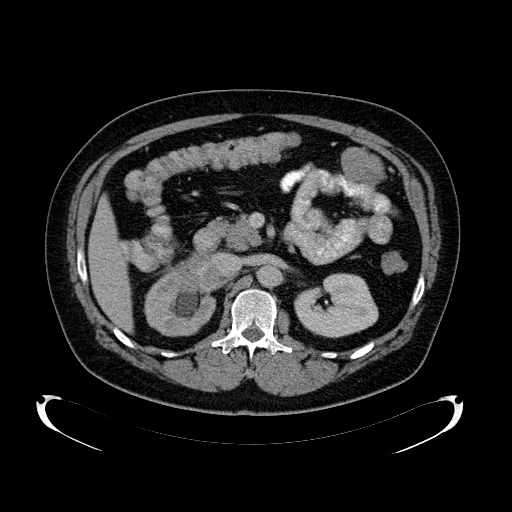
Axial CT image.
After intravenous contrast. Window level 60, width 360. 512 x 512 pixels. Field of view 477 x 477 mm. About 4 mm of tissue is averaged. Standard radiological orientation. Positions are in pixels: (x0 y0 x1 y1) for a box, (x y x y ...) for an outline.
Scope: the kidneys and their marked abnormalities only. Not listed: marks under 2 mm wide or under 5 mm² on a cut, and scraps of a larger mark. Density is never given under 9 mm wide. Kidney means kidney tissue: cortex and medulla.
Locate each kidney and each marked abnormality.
Right kidney tissue: in two parts, outline (177 266 182 267 184 271 188 271 191 279 188 280 190 281 185 290 180 290 171 304 170 310 176 317 188 319 199 308 204 298 211 297 215 301 215 310 207 323 195 333 186 336 174 336 165 334 154 329 150 322 148 324 147 321 147 294 155 283) and (198 251 214 267); the slice crosses its middle third. Left kidney tissue: (293 272 380 339), cut through its middle third.
| Finding and side | Description | Size on this cut | Attenuation | Position |
|---|---|---|---|---|
| abnormality, right kidney | anteromedial part | 42 x 34 mm | mean about 70 HU, similar to the adjacent parenchyma (60 HU) | (181 254 222 292) |
No focal abnormality is marked in the left kidney on this image.